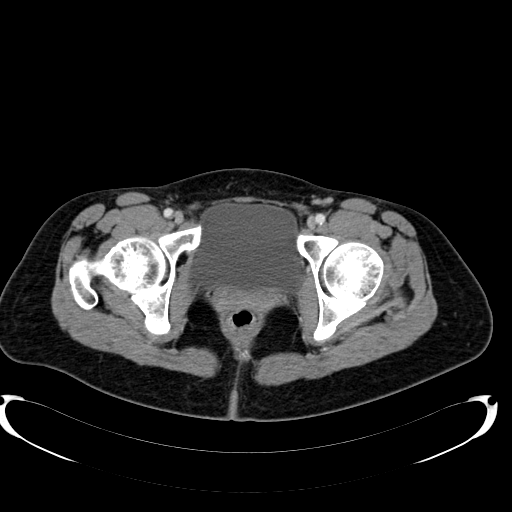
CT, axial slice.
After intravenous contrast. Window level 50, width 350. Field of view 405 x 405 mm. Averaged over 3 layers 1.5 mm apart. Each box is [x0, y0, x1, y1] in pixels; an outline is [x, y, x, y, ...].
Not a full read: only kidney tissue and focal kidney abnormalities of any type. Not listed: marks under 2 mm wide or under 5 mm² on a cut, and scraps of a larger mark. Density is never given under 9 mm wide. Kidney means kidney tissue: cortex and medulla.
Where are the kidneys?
This slice is roughly 18 cm below the level of the kidney and shows no kidney.
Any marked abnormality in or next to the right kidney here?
No.
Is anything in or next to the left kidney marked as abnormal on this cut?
No.